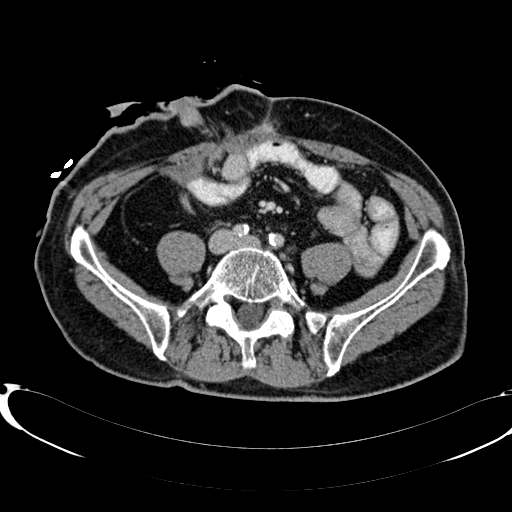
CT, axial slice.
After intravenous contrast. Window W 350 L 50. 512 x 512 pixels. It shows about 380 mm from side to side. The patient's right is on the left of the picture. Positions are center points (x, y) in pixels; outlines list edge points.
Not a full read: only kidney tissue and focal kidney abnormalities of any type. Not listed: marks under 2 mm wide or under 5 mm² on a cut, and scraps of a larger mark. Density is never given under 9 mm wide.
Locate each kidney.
No kidney is on this slice, which lies less than 3 cm below the level of the kidney.
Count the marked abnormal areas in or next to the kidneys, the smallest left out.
None.